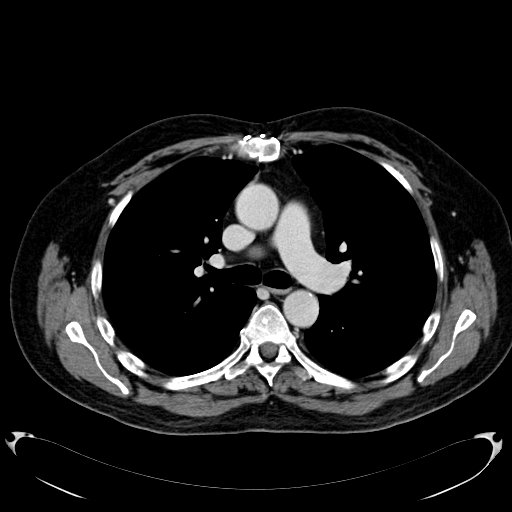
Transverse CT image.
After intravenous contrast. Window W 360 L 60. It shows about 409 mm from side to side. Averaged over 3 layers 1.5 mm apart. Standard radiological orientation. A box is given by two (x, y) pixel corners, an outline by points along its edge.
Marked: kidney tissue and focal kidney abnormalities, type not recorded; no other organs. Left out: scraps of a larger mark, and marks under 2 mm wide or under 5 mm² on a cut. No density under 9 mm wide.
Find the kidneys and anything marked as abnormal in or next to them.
This slice is roughly 15 cm above the level of the kidneys and shows no kidney.